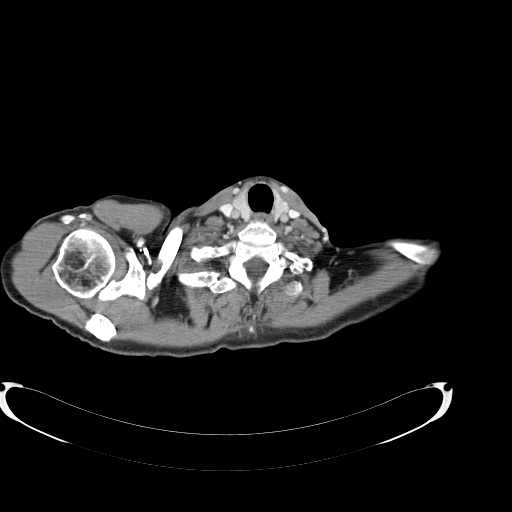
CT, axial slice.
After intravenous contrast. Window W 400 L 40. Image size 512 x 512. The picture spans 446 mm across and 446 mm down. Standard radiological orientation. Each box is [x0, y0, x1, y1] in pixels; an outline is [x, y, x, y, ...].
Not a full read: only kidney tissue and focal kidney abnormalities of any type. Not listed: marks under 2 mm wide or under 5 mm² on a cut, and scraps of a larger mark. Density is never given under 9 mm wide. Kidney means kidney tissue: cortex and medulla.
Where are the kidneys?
The slice lies above the level of the kidneys, by about 30 cm; no kidney tissue is cut.
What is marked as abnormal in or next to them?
None.